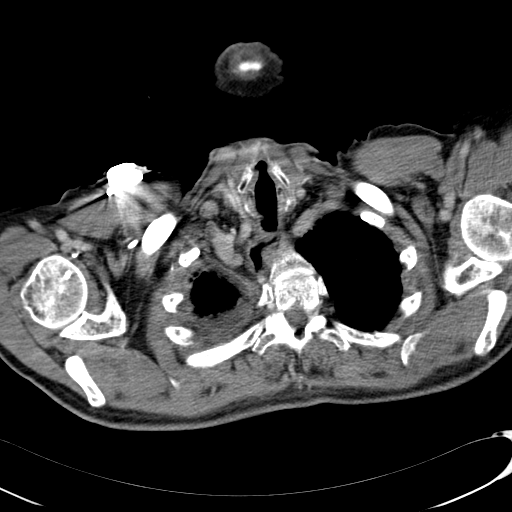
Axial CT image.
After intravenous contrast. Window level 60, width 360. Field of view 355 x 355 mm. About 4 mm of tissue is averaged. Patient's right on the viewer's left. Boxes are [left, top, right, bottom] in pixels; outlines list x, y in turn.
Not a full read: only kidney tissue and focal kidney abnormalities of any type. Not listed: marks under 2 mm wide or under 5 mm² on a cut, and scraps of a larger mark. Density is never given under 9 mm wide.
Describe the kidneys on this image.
No kidney is on this slice, which lies roughly 24 cm above the level of the kidneys.